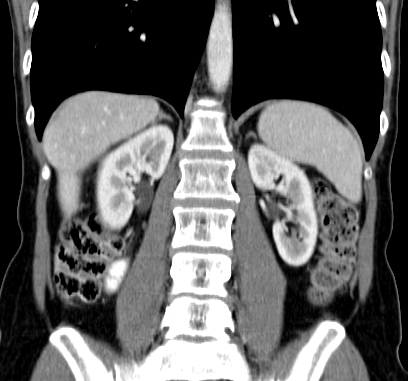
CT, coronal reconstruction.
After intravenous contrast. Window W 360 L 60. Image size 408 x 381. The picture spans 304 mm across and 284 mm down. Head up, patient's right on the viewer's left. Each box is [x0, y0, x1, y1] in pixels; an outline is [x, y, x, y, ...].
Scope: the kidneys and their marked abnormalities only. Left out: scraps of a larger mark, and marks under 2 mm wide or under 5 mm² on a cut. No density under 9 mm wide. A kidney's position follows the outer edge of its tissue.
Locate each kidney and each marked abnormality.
Right kidney [94, 123, 176, 233]. The left renal parenchyma is at [246, 142, 320, 268].
No focal abnormality is marked in either kidney on this image.